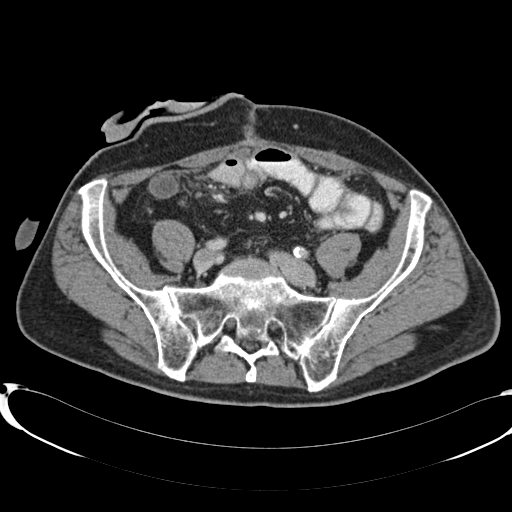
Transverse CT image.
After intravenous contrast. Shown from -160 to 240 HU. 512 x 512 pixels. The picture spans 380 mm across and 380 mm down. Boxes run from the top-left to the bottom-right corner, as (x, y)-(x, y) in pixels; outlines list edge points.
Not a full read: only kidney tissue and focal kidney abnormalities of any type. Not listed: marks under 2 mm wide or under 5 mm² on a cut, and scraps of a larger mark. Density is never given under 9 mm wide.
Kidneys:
This slice is roughly 5 cm below the level of the kidney and shows no kidney.